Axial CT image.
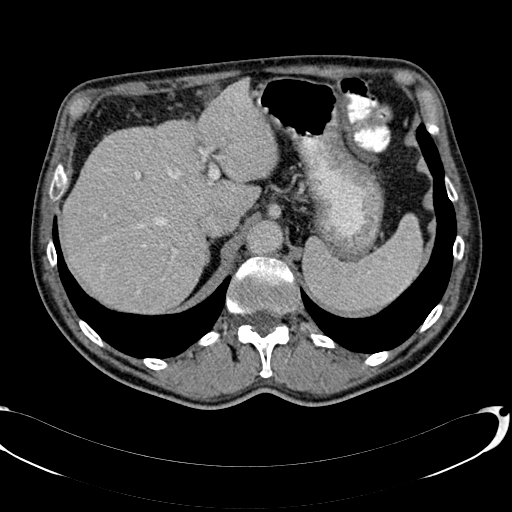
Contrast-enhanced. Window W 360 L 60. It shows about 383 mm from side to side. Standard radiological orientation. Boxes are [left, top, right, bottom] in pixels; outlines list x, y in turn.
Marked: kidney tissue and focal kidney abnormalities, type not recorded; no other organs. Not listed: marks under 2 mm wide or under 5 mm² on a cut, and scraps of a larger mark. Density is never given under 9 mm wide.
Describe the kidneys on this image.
This slice is less than 3 cm above the level of the kidneys and shows no kidney.